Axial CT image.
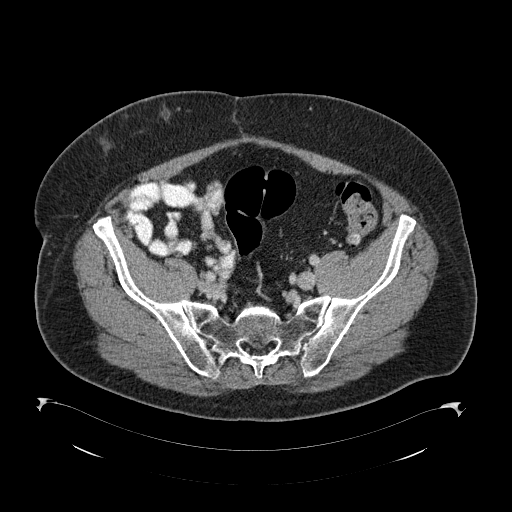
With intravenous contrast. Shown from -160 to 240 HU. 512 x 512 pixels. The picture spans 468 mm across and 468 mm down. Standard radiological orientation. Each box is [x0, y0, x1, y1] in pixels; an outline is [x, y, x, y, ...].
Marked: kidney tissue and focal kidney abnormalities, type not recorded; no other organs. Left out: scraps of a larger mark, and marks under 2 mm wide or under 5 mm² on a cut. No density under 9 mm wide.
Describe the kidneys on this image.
This slice is roughly 12 cm below the level of the kidneys and shows no kidney.